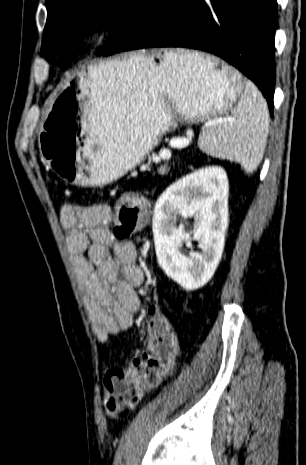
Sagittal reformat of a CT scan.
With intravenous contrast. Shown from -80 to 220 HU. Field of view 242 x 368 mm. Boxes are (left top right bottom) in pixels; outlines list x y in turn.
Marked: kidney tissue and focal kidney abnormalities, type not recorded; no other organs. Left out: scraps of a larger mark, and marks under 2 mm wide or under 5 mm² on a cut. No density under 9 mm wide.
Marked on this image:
The left renal parenchyma is at (150 163 231 292).
11 by 8 mm focal abnormality of the left kidney, interpolar region, at (174 213 189 227).